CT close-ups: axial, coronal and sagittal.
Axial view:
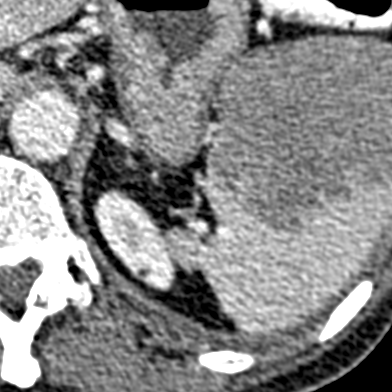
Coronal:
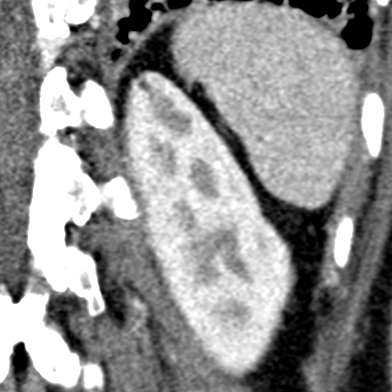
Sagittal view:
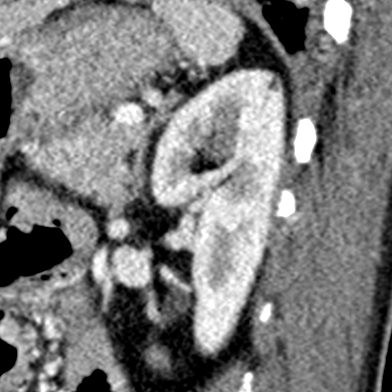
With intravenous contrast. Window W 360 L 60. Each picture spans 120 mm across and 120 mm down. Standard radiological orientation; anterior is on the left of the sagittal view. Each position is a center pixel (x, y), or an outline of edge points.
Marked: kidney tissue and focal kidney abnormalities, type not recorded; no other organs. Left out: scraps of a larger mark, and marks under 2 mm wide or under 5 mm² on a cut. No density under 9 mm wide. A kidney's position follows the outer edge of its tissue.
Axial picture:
Left kidney tissue: outline (107, 191) (122, 191) (128, 197) (132, 197) (144, 211) (152, 213) (155, 222) (158, 223) (161, 232) (171, 248) (171, 260) (175, 268) (175, 282) (168, 289) (159, 289) (157, 285) (149, 283) (147, 275) (150, 270) (147, 267) (135, 269) (125, 259) (119, 257) (115, 249) (109, 247) (107, 236) (103, 233) (102, 228) (99, 227) (99, 216) (97, 213) (99, 197); the slice crosses its upper third.
- Focal abnormality of the left kidney, at center (143, 273); under 5 mm on this cut.
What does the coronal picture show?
Left kidney tissue: outline (149, 74) (166, 77) (184, 91) (190, 100) (200, 109) (207, 121) (224, 140) (240, 170) (250, 183) (262, 208) (263, 216) (272, 224) (288, 247) (289, 256) (292, 261) (292, 289) (286, 309) (279, 321) (278, 328) (269, 348) (252, 371) (242, 377) (227, 371) (207, 350) (183, 313) (178, 301) (173, 296) (156, 252) (153, 222) (144, 196) (133, 173) (133, 148) (128, 138) (130, 101) (135, 88) (147, 92) (150, 91) (151, 88) (145, 79).
Focal abnormality of the left kidney, upper third, 5 by 4 mm, at center (144, 86).
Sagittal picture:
Left kidney tissue: outline (241, 69) (263, 70) (271, 78) (267, 86) (268, 89) (271, 91) (278, 90) (282, 93) (284, 106) (283, 149) (279, 160) (278, 180) (267, 212) (260, 263) (253, 280) (253, 285) (228, 336) (215, 350) (206, 352) (198, 344) (194, 332) (196, 301) (193, 294) (192, 255) (189, 244) (193, 238) (193, 224) (197, 218) (187, 208) (170, 208) (162, 203) (156, 197) (153, 190) (152, 173) (158, 141) (176, 111) (206, 86).
- Left renal focal abnormality, at center (272, 85); smaller than 5 mm in this plane.
The focal abnormality at center (143, 273) (axial), center (144, 86) (coronal) and center (272, 85) (sagittal) is one and the same: left kidney, posterior upper third, under 5 mm on the axial cut.